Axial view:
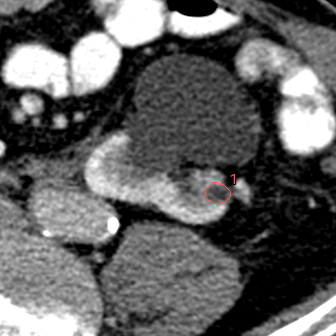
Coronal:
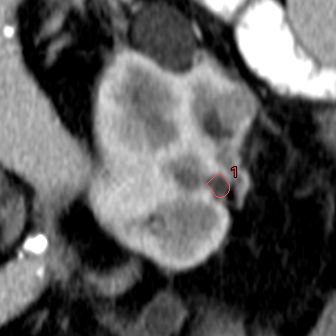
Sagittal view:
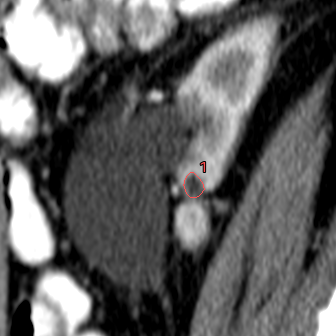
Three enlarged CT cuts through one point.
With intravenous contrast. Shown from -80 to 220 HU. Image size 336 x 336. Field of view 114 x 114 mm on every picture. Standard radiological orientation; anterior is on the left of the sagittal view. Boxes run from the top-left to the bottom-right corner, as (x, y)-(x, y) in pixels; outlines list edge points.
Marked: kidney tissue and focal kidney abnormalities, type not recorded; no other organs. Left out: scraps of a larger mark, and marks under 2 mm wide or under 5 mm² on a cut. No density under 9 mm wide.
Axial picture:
The left renal parenchyma is at (83, 133)-(234, 224).
1. 8 x 6 mm focal lesion of the left kidney, lateral part.
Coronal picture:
Left kidney tissue: (87, 45)-(260, 274).
1. Focal lesion of the left kidney, lateral part, 7 x 7 mm.
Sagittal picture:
Left kidney (173, 16)-(277, 246).
1. Focal lesion of the left kidney, 8 x 6 mm.
Axial (205, 182)-(231, 204), coronal (206, 173)-(230, 198) and sagittal (183, 172)-(205, 198) show the same focal lesion: left kidney, lateral part, at the junction of the lower pole and mid portion, 7 mm wide, 6 mm deep and 7 mm tall on these cuts.